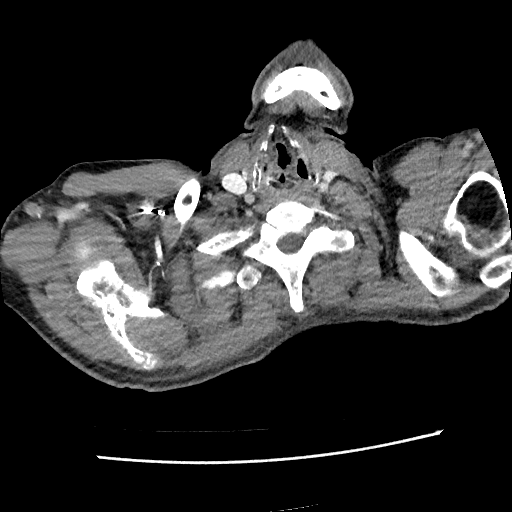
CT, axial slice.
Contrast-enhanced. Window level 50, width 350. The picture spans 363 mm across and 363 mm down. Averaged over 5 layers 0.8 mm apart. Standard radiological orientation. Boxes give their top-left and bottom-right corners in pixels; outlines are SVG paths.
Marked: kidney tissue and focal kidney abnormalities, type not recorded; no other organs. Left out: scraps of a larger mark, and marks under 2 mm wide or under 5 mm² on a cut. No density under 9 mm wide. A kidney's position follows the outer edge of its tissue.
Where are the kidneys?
This slice is roughly 23 cm above the level of the kidneys and shows no kidney.
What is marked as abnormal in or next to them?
None.